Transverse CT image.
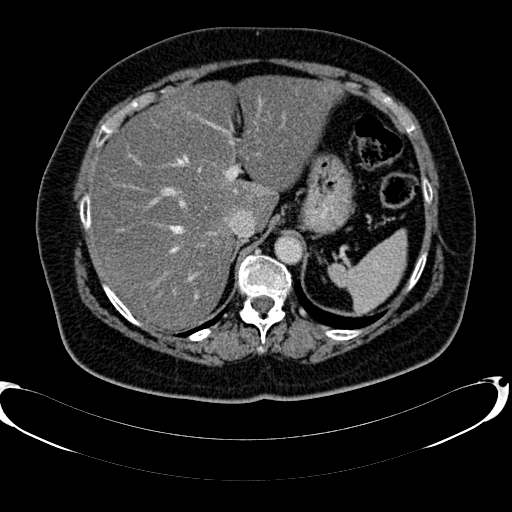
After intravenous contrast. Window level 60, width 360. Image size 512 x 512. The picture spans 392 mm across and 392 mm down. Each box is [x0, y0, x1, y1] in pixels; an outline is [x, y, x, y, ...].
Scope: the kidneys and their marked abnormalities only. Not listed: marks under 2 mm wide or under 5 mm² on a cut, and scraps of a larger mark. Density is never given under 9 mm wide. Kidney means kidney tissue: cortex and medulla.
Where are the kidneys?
No kidney is on this slice, which lies less than 3 cm above the level of the kidneys.
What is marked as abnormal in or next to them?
None.